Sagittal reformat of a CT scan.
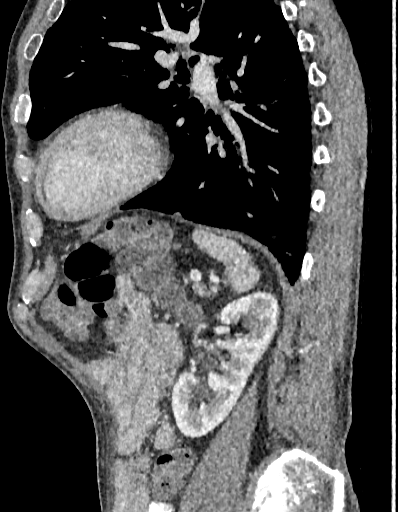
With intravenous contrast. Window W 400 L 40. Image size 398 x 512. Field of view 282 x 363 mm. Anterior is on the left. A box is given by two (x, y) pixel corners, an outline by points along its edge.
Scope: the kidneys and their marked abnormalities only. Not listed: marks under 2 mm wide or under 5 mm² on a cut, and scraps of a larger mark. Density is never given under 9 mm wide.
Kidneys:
The left renal parenchyma is at (170, 289)-(281, 440).
No lesion is recorded in the left kidney on this cut.